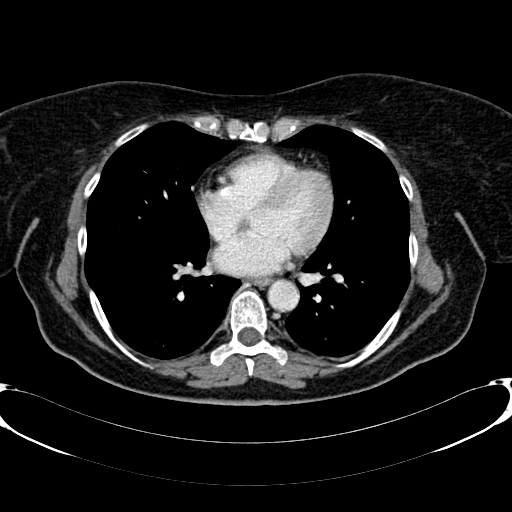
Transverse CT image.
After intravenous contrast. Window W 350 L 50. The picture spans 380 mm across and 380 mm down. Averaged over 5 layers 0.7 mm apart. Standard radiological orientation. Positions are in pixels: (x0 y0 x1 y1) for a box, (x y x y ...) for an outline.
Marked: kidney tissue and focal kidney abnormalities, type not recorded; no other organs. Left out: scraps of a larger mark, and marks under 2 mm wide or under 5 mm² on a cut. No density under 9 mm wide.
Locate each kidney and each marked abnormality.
This slice is about 11 cm above the level of the kidney and shows no kidney.